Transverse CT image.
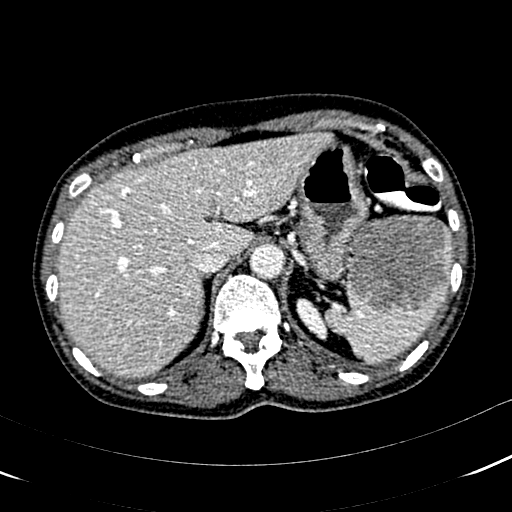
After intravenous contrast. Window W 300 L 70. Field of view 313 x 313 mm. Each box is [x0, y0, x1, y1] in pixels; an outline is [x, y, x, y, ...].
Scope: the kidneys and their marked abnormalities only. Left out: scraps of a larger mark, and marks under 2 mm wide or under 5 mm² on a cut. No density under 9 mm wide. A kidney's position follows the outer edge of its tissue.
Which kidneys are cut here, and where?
The right kidney ends at about this level. Left kidney tissue: outline [299, 298, 308, 298, 321, 311, 322, 316, 326, 319, 327, 325, 329, 326, 329, 329, 327, 330, 329, 330, 329, 334, 327, 335, 327, 339, 321, 339, 320, 337, 316, 336, 317, 334, 316, 333, 307, 324, 304, 324, 303, 320, 299, 316, 298, 307, 296, 306, 298, 303]; the slice crosses its upper third.
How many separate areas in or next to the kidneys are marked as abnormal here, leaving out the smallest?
None to list on this cut.